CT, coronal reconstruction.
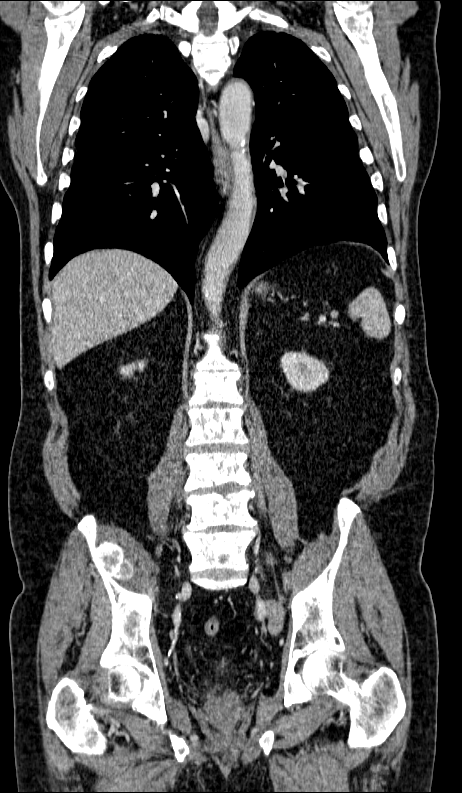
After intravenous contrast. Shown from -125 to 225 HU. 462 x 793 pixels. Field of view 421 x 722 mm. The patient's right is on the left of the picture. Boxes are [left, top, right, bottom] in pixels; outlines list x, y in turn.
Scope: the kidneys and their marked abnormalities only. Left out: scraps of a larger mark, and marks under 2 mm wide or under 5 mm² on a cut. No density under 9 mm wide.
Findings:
Right kidney [116, 357, 150, 378]. The left renal parenchyma is at [278, 349, 332, 393].
No focal abnormality is marked in the left kidney on this image.